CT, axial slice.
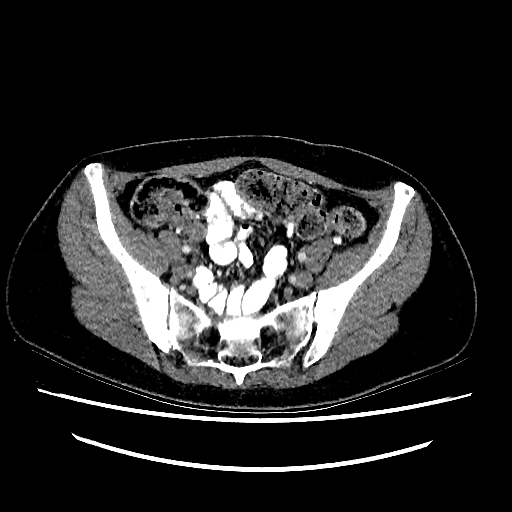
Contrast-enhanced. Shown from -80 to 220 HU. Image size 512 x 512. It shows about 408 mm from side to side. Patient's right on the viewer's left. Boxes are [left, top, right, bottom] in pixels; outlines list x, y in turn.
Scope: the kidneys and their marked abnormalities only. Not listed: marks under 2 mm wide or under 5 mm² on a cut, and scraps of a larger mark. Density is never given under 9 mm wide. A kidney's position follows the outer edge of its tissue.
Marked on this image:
The slice lies below the level of the kidneys, by roughly 10 cm; no kidney tissue is cut.